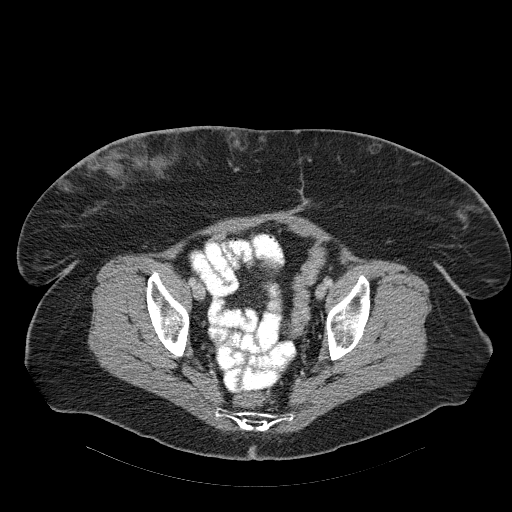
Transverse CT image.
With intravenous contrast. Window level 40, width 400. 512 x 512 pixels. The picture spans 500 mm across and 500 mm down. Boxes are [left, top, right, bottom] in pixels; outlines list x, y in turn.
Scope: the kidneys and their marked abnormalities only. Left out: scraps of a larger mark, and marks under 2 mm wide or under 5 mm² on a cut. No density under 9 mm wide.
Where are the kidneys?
No kidney is on this slice, which lies roughly 17 cm below the level of the kidneys.
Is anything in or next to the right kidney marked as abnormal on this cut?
No.
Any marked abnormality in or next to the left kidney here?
No.